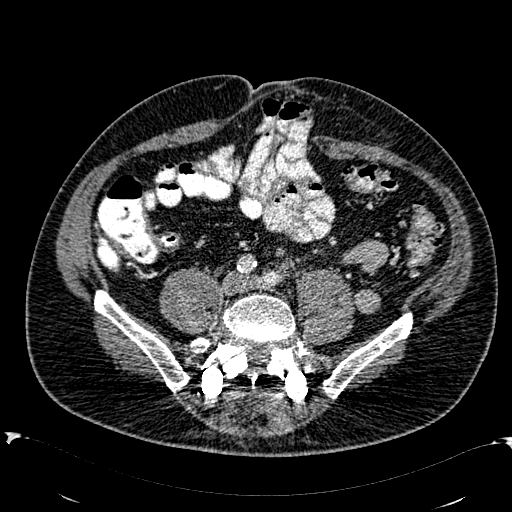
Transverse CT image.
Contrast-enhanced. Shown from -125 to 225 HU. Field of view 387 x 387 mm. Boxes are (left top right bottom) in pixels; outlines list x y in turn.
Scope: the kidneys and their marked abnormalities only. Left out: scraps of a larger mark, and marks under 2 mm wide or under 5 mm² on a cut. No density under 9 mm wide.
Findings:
The slice lies below the level of the kidneys, by roughly 5 cm; no kidney tissue is cut.